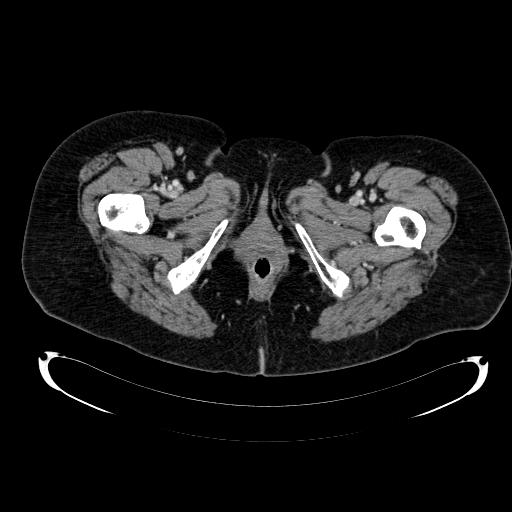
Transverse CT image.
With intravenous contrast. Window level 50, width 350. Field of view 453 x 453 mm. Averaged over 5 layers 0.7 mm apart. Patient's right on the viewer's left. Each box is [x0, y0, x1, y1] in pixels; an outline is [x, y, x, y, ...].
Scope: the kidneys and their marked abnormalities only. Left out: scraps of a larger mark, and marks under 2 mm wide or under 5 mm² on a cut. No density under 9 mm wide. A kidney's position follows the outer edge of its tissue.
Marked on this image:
This slice is about 21 cm below the level of the kidneys and shows no kidney.